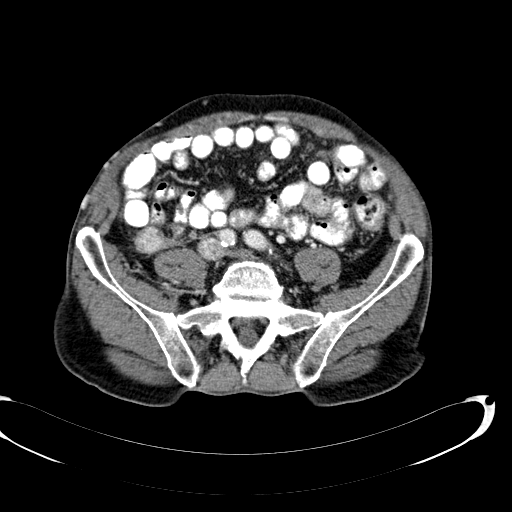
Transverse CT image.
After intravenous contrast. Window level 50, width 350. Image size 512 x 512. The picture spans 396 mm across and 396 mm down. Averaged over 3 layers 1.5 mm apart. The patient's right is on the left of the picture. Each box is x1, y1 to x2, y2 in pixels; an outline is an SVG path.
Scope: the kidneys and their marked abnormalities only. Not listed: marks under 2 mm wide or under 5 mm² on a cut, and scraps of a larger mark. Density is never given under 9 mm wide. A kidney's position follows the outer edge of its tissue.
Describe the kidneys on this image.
This slice is about 5 cm below the level of the kidney and shows no kidney.